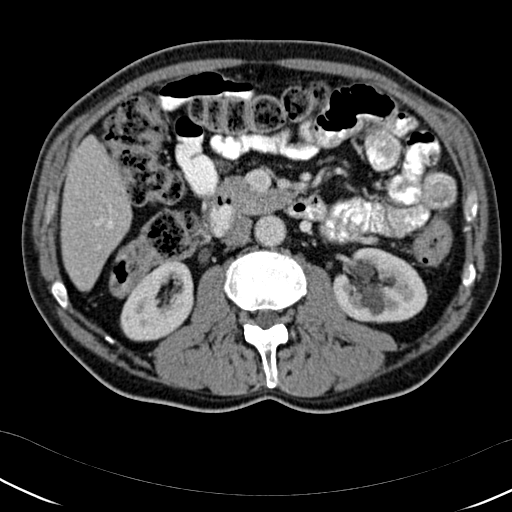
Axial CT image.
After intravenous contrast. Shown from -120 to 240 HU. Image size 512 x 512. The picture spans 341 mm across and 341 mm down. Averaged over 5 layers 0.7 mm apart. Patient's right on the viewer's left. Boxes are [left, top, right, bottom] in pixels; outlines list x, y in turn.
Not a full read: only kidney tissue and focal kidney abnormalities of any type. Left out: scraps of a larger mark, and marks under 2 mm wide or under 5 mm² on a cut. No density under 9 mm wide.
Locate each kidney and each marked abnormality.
The right renal parenchyma is at [120, 258, 195, 341]. The left renal parenchyma is at [332, 246, 429, 323].
No focal lesion is recorded in the right kidney on this cut.